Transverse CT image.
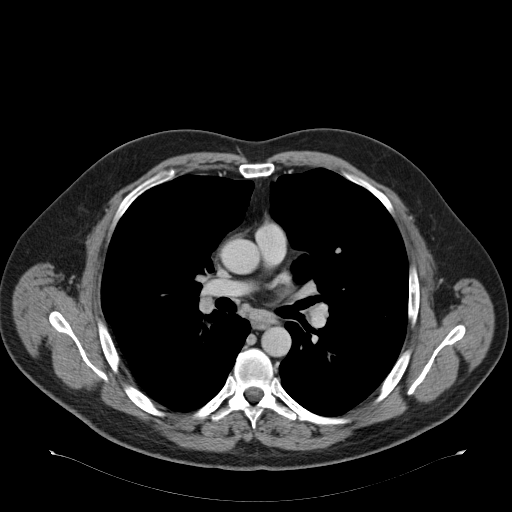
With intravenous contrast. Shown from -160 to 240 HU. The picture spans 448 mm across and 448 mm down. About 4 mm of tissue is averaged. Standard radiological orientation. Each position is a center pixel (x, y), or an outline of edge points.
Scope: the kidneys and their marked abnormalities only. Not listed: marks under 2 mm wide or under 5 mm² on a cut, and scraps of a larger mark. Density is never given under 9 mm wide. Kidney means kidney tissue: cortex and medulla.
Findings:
The slice lies above the level of the kidneys, by roughly 16 cm; no kidney tissue is cut.